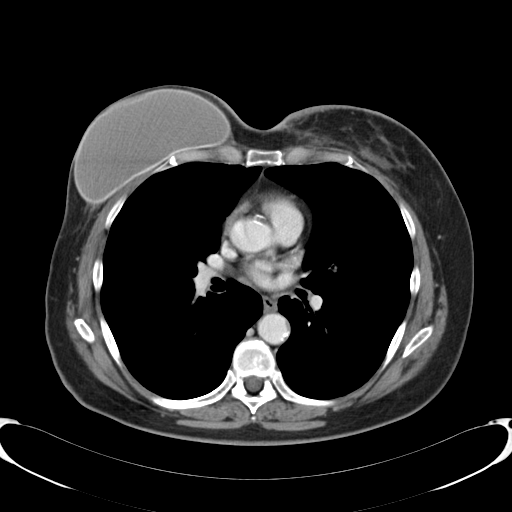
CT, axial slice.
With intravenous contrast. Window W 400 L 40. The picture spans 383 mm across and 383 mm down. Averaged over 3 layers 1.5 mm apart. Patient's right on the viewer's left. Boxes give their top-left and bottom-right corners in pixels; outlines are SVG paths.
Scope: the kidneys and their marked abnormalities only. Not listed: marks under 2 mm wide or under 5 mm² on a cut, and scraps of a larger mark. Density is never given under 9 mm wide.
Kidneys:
This slice is roughly 13 cm above the level of the kidneys and shows no kidney.